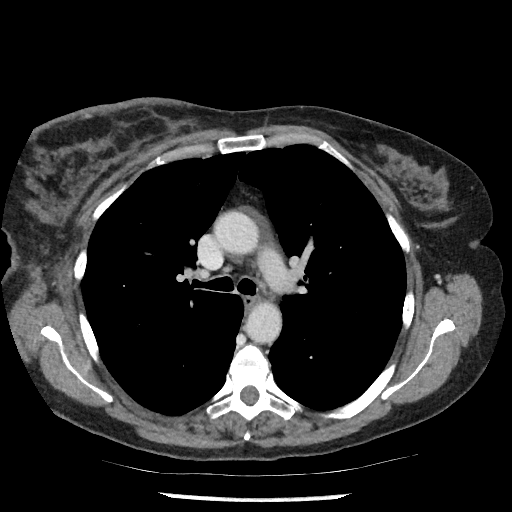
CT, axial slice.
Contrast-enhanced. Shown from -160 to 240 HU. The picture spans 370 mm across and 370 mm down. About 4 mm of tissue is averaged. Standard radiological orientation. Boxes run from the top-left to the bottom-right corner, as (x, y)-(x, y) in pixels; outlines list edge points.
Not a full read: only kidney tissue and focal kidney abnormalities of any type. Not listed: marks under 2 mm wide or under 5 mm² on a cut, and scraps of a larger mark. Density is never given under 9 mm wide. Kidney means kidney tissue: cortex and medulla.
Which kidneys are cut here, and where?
This slice is about 17 cm above the level of the kidneys and shows no kidney.
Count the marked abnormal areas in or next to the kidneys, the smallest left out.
None.